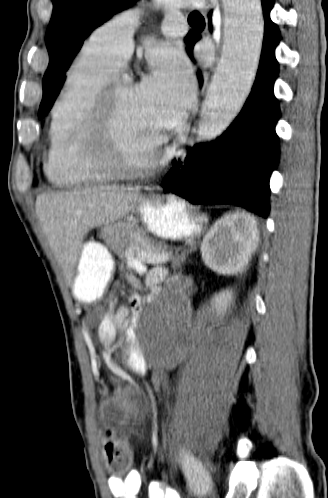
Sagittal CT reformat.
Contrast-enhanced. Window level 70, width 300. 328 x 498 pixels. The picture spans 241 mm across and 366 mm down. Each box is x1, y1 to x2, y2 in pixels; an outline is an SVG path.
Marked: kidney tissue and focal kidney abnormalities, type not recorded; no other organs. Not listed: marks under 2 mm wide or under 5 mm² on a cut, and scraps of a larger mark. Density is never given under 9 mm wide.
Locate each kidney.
Left kidney tissue: in two parts, outline M230 210H243L251 215H254L256 223L260 230V243L257 252L250 267L246 273L241 277L217 274L209 268L202 259V239L215 221Z and outline M227 288H235V294L232 298V302L229 304L228 307L225 310L218 311L216 309L214 303V297L217 293L223 291Z.
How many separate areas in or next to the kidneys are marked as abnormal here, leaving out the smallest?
None.
No focal abnormality is recorded in the left kidney on this cut.